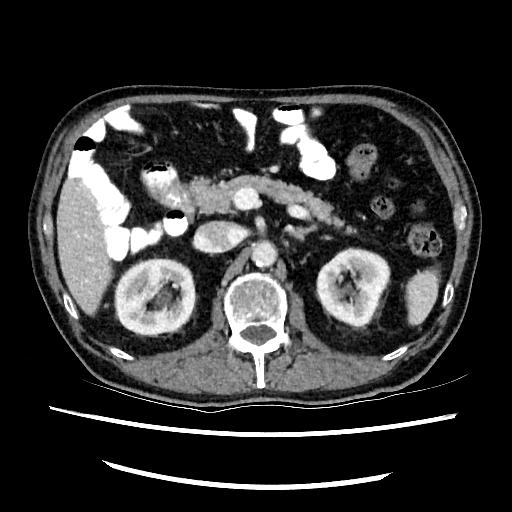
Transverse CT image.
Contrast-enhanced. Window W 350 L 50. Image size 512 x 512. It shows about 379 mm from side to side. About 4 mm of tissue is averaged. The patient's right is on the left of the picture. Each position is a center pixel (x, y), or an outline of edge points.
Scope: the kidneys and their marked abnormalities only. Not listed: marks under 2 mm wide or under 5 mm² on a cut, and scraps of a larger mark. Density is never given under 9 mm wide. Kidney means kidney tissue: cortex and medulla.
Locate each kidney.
Right kidney tissue: outline (150, 259) (169, 259) (174, 262) (181, 263) (189, 270) (190, 275) (193, 278) (193, 283) (195, 284) (196, 292) (196, 304) (194, 304) (193, 312) (188, 322) (183, 324) (177, 331) (164, 332) (163, 334) (155, 336) (138, 334) (137, 332) (130, 331) (124, 327) (118, 319) (118, 317) (116, 316) (115, 305) (116, 288) (118, 287) (120, 278) (123, 276) (123, 274) (132, 266) (137, 265) (140, 262) (148, 261). Left kidney tissue: outline (347, 249) (365, 250) (380, 255) (383, 259) (385, 259) (389, 267) (389, 282) (386, 285) (385, 289) (382, 291) (376, 311) (374, 312) (370, 322) (362, 327) (354, 327) (348, 323) (344, 323) (341, 320) (336, 319) (323, 307) (322, 302) (320, 301) (320, 298) (317, 295) (318, 273) (320, 272) (322, 267) (329, 262) (336, 254) (338, 254) (340, 251), cut through its upper pole.
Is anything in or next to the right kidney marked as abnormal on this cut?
No. The right kidney shows no marked lesion here.
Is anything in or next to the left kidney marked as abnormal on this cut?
No. No lesion is recorded in the left kidney on this cut.